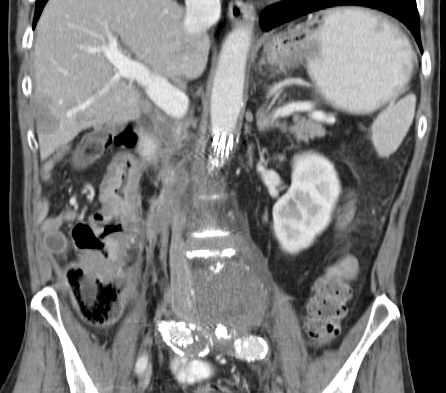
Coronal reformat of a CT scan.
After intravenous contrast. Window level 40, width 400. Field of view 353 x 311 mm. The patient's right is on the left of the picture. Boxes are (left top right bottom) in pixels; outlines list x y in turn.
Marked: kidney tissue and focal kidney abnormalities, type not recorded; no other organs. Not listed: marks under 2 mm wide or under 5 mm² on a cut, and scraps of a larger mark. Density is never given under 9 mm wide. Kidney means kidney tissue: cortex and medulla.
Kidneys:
The right kidney is not seen on this cut. Left kidney (271 151 343 256).